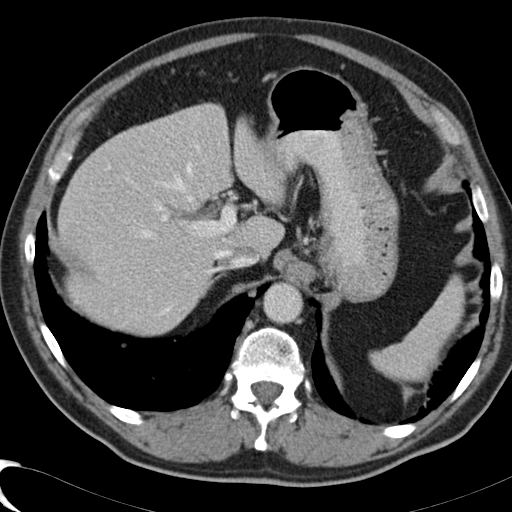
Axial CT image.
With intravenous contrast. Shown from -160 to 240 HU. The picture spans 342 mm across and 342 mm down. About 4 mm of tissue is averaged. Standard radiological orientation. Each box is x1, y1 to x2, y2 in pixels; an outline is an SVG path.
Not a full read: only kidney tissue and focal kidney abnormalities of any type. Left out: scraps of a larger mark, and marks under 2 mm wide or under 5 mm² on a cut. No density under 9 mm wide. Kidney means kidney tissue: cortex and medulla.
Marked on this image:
No kidney is on this slice, which lies roughly 3 cm above the level of the kidneys.